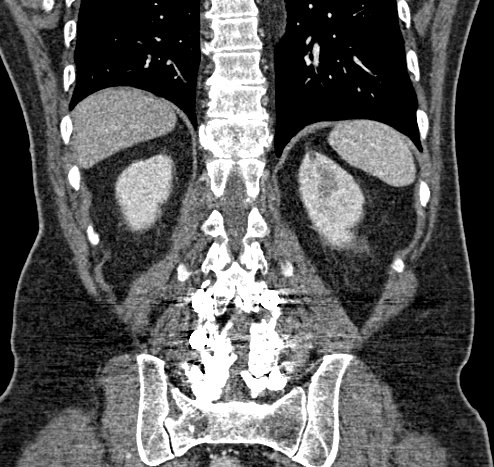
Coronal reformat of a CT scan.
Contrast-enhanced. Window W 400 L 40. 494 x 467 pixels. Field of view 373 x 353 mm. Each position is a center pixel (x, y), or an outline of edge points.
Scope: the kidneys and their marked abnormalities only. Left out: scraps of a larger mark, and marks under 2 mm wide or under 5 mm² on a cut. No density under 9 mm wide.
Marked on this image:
Right kidney tissue: outline (158, 155) (166, 155) (172, 160) (173, 169) (171, 190) (168, 194) (166, 202) (163, 205) (162, 212) (158, 215) (157, 218) (154, 219) (150, 226) (145, 230) (134, 230) (124, 223) (124, 215) (122, 213) (122, 210) (119, 208) (118, 200) (116, 198) (116, 179) (128, 166) (134, 162) (147, 160) (153, 156). Left kidney tissue: outline (309, 152) (310, 153) (308, 157) (312, 160) (315, 160) (318, 157) (316, 153) (317, 152) (335, 162) (355, 180) (363, 193) (364, 207) (360, 222) (356, 230) (354, 245) (330, 245) (328, 241) (318, 233) (311, 222) (306, 206) (301, 198) (301, 187) (300, 182) (298, 180) (302, 160) (306, 153).
- Abnormality of the left kidney, upper pole, 7 x 6 mm, at center (313, 156).
No abnormality is recorded in the right kidney on this cut.